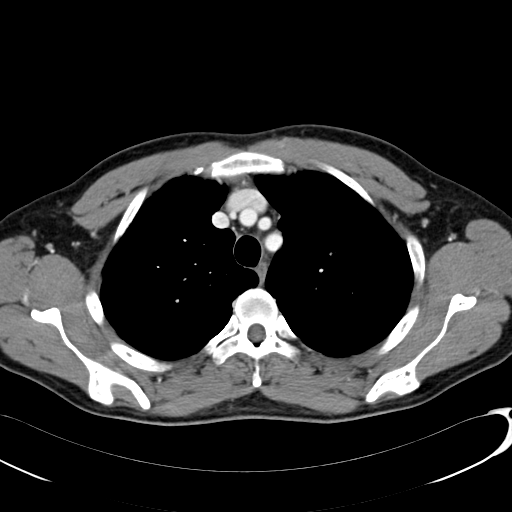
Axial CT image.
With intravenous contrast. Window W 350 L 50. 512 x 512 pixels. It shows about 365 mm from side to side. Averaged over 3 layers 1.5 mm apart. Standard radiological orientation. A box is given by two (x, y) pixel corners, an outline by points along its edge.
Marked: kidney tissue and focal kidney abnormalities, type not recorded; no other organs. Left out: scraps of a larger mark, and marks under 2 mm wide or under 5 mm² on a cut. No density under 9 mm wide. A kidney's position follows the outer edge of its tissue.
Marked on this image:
The slice lies above the level of the kidneys, by about 22 cm; no kidney tissue is cut.